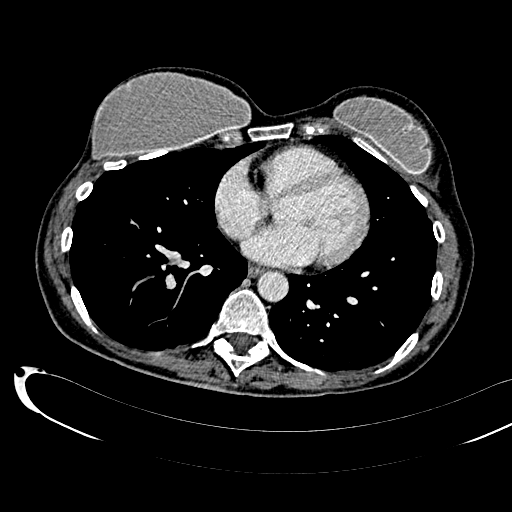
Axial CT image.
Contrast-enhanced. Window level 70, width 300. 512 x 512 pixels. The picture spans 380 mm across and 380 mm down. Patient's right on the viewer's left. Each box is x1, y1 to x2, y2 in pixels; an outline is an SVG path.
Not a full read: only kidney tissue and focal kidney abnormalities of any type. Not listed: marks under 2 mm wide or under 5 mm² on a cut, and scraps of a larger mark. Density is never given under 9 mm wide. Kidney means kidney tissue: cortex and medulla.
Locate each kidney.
This slice is roughly 7 cm above the level of the kidneys and shows no kidney.
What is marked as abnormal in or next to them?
None.